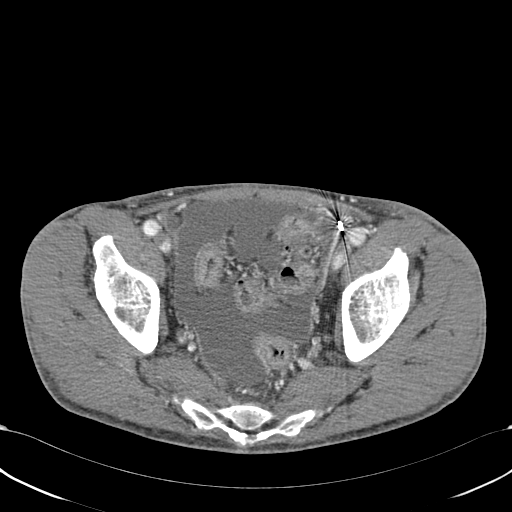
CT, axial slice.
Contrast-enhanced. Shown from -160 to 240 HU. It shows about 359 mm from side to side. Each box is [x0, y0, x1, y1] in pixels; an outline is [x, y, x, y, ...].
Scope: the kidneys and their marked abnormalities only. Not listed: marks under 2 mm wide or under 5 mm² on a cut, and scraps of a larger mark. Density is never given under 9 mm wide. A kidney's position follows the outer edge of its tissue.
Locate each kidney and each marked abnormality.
This slice is about 11 cm below the level of the kidney and shows no kidney.